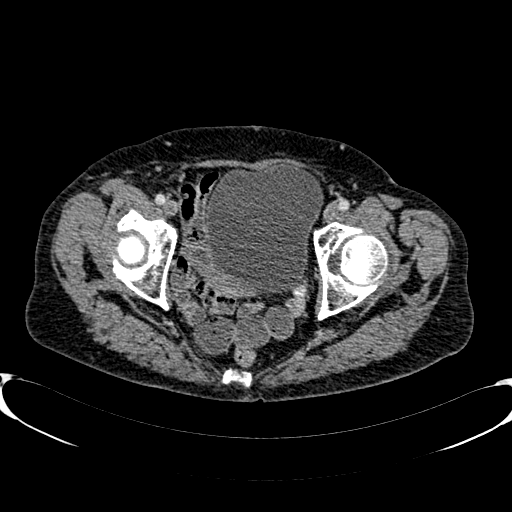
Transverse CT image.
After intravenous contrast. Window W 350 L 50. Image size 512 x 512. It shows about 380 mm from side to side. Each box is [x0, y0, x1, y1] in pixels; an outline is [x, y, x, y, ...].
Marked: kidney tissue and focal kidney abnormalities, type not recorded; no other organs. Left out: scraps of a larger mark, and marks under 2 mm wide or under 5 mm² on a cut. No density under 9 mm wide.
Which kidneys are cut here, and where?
The slice lies below the level of the kidney, by roughly 11 cm; no kidney tissue is cut.
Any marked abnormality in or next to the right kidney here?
No.
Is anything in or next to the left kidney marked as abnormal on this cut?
No.